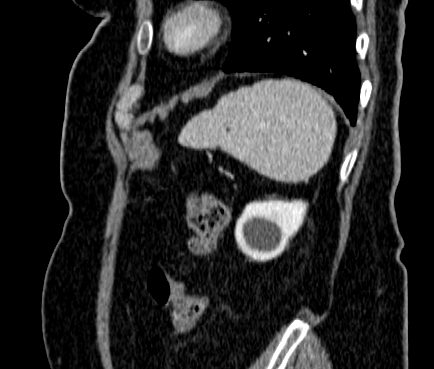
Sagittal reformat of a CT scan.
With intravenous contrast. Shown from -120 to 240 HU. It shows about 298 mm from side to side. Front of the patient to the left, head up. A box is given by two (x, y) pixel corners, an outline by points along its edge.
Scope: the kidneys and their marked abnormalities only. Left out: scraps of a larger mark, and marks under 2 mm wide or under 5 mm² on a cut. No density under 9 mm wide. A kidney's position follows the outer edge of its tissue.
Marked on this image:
Left kidney tissue: outline (255, 201) (304, 201) (307, 204) (307, 209) (305, 211) (305, 220) (299, 229) (293, 234) (282, 253) (277, 257) (274, 257) (270, 260) (266, 260) (264, 262) (257, 262) (248, 257) (238, 247) (236, 242) (237, 219) (240, 216) (241, 212).
28 by 24 mm focal abnormality of the left kidney, outline (254, 216) (261, 216) (267, 220) (272, 220) (277, 223) (282, 233) (281, 242) (278, 247) (271, 251) (257, 251) (255, 249) (252, 249) (246, 244) (246, 241) (243, 236) (243, 225) (250, 218); attenuation near 10 HU, near water density, lower than the kidney tissue beside it (about 180 HU).